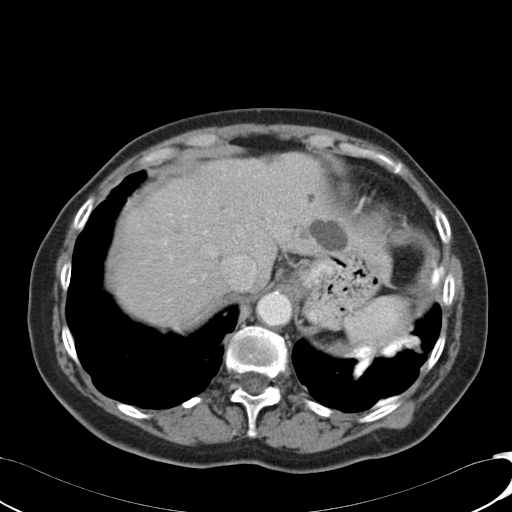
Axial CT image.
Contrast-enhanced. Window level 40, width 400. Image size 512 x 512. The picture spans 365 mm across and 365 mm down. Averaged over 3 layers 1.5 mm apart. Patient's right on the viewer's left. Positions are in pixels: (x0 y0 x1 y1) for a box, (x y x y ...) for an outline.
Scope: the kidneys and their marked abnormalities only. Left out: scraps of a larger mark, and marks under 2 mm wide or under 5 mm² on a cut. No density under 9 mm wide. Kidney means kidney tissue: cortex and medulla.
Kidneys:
The slice lies above the level of the kidneys, by less than 3 cm; no kidney tissue is cut.